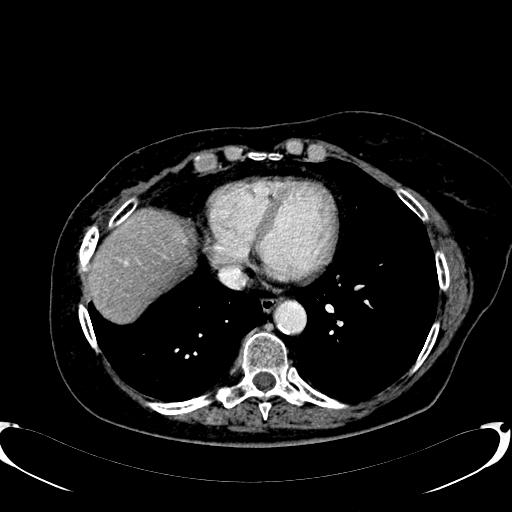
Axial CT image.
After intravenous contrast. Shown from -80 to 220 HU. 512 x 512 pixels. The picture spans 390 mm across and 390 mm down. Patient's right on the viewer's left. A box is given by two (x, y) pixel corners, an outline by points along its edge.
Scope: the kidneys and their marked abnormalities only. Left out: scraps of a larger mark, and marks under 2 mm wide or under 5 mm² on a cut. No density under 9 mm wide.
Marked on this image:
No kidney is on this slice, which lies roughly 9 cm above the level of the kidney.